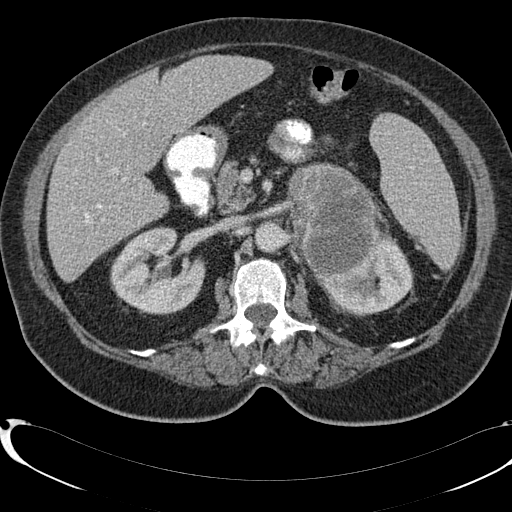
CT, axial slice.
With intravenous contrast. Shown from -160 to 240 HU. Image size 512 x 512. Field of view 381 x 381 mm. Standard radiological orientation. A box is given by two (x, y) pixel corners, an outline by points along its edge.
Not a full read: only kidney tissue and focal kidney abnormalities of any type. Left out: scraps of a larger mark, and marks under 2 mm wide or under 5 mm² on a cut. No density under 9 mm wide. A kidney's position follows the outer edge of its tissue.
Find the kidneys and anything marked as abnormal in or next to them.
Right kidney tissue: (109, 226)-(208, 315), at the level of its interpolar region. Left kidney tissue: outline (387, 241) (392, 242) (398, 246) (400, 252) (404, 255) (407, 262) (409, 263) (411, 273) (413, 274) (413, 288) (410, 292) (392, 308) (383, 310) (382, 312) (378, 313) (359, 314) (352, 312) (351, 310) (345, 309) (337, 304) (324, 289) (322, 285) (322, 278) (323, 279) (324, 276) (339, 276) (345, 274) (359, 265) (367, 256) (368, 253) (370, 253) (371, 250) (380, 242).
Mass next to the left kidney, 86 mm, outline (312, 163) (328, 163) (346, 169) (358, 180) (363, 190) (371, 201) (372, 214) (374, 219) (374, 236) (370, 241) (370, 247) (366, 253) (366, 257) (360, 265) (346, 274) (340, 276) (319, 274) (315, 272) (312, 268) (302, 240) (299, 204) (296, 197) (290, 191) (291, 179) (301, 168); more likely adrenal than renal; about 40 HU inside, darker than the nearby kidney tissue (about 95 HU).
No focal lesion is recorded in the right kidney on this cut.